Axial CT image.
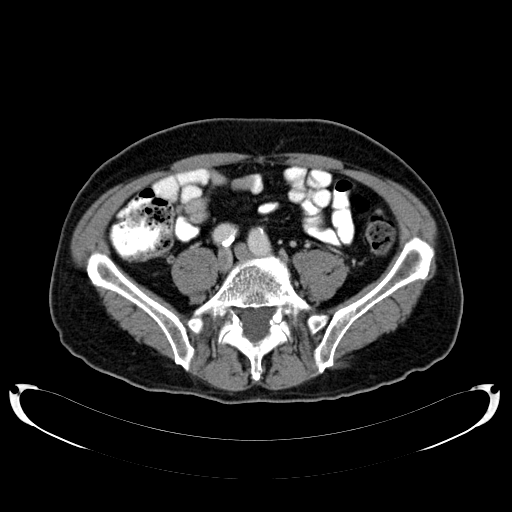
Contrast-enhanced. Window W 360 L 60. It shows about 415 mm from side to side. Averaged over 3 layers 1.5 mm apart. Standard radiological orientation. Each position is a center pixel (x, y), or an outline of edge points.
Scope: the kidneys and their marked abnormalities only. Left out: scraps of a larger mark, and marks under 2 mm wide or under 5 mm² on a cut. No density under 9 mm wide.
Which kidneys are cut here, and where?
This slice is about 6 cm below the level of the kidneys and shows no kidney.
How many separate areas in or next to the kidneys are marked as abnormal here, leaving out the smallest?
None.